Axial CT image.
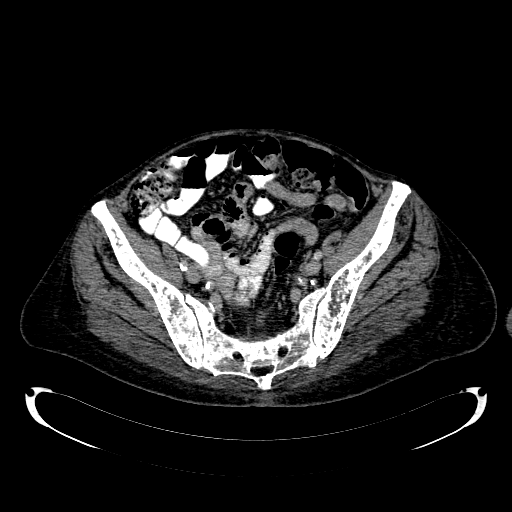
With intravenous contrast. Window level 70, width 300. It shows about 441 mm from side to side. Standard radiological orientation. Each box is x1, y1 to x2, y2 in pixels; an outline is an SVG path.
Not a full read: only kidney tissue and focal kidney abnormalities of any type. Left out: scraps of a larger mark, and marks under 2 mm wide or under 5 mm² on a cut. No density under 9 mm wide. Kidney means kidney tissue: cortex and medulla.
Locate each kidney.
The slice lies below the level of the kidneys, by about 4 cm; no kidney tissue is cut.
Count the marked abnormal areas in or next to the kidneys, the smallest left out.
None.